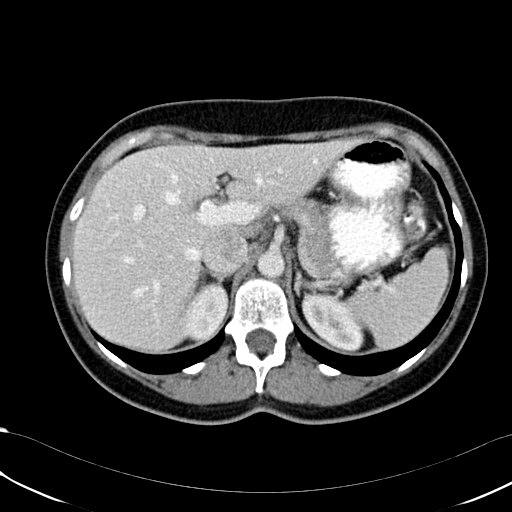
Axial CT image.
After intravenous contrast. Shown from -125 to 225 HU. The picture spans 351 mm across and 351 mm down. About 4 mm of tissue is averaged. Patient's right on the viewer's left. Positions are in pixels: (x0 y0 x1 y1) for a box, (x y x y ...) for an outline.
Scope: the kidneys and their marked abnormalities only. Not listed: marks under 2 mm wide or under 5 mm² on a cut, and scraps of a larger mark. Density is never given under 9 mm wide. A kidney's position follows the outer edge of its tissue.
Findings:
The right renal parenchyma is at (183 282 230 342), at the level of its upper pole. The left renal parenchyma is at (300 292 366 353), at the level of its upper pole.
No focal lesion is recorded in either kidney on this cut.